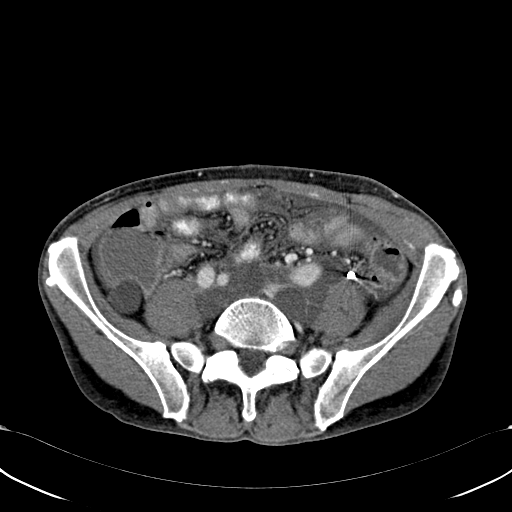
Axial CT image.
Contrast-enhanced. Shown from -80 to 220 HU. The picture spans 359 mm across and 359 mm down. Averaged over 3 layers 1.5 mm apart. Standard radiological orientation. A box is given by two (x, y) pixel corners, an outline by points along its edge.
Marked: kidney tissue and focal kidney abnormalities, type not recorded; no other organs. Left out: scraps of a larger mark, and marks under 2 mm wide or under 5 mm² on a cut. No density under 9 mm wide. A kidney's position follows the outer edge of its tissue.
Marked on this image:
This slice is about 4 cm below the level of the kidney and shows no kidney.